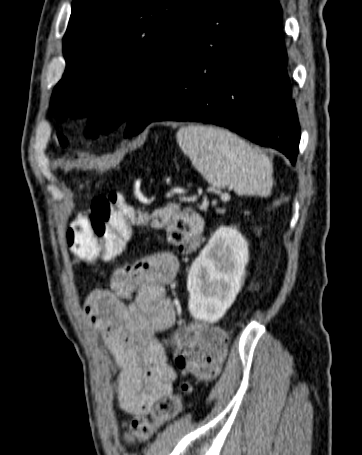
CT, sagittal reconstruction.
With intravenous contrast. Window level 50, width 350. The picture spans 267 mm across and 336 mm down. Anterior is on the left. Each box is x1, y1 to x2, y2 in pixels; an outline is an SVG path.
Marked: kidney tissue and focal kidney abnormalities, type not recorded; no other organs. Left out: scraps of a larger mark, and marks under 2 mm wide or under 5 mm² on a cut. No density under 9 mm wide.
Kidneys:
Left kidney tissue: x1=185 y1=224 x2=251 y2=325.
The left kidney shows no marked lesion here.